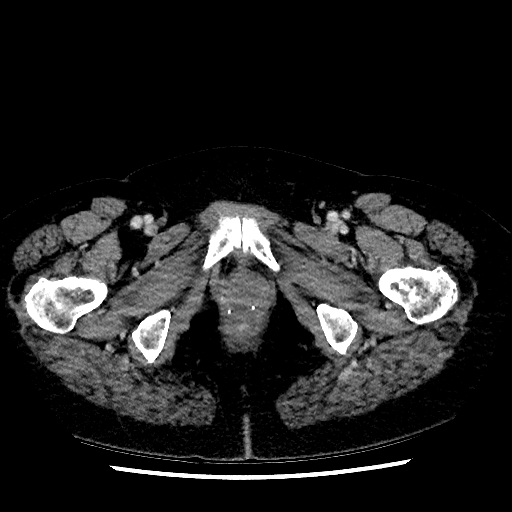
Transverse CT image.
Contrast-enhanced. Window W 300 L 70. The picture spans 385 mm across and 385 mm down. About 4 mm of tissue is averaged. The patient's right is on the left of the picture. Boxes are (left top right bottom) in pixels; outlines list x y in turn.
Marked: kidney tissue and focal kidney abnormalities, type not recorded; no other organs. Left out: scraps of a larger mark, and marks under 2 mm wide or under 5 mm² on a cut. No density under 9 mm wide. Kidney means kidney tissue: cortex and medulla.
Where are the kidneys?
This slice is roughly 22 cm below the level of the kidneys and shows no kidney.
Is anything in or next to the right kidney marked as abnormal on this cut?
No.
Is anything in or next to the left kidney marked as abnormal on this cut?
No.